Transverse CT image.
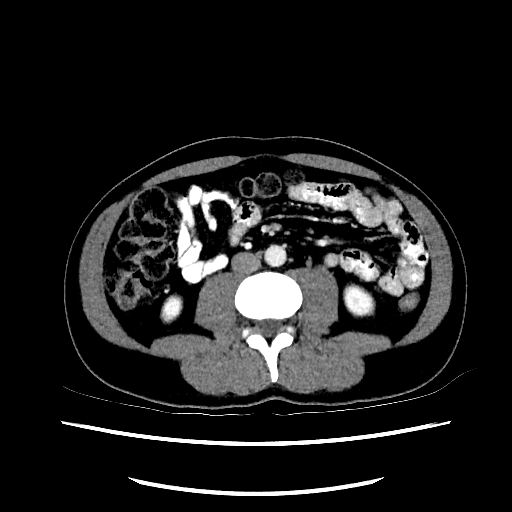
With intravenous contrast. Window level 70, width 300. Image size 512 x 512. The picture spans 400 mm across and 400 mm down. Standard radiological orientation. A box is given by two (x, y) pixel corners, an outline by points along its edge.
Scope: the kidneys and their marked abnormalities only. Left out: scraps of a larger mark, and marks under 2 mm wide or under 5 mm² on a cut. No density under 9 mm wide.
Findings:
The right renal parenchyma is at (161, 294)-(184, 322); the slice crosses its lower pole. Left kidney (341, 282)-(377, 319); the slice crosses its lower pole.
No focal abnormality is marked in either kidney on this image.